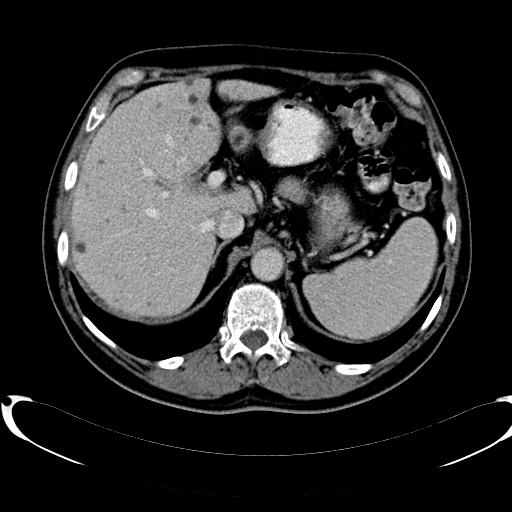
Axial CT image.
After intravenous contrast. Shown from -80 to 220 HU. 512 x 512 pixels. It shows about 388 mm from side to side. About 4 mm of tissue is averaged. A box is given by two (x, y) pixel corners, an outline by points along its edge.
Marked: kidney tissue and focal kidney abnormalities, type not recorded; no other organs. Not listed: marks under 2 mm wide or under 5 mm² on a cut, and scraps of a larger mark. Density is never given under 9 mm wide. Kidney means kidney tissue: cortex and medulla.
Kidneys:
The slice lies above the level of the kidneys, by about 3 cm; no kidney tissue is cut.